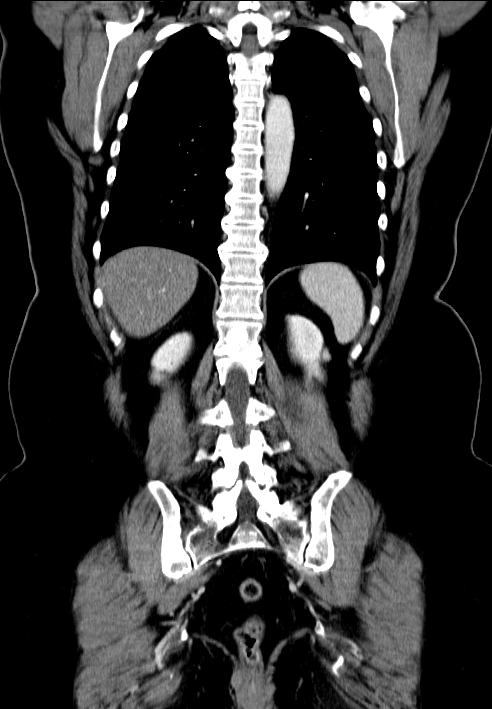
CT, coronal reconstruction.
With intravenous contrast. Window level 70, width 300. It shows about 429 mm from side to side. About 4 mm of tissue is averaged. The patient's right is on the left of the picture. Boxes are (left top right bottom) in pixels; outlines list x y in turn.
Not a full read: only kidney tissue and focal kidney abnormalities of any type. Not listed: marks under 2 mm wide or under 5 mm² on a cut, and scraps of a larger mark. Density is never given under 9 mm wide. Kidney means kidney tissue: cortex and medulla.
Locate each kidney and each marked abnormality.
Right kidney tissue: outline (180 334 187 334 190 337 188 352 185 355 180 366 175 371 168 372 165 376 163 383 156 383 153 380 152 363 153 356 168 339 175 335). Left kidney tissue: outline (291 315 302 315 309 319 314 323 322 334 323 349 328 351 329 358 321 362 321 370 323 376 321 380 317 380 313 376 309 376 306 372 304 365 292 352 288 323 288 318).